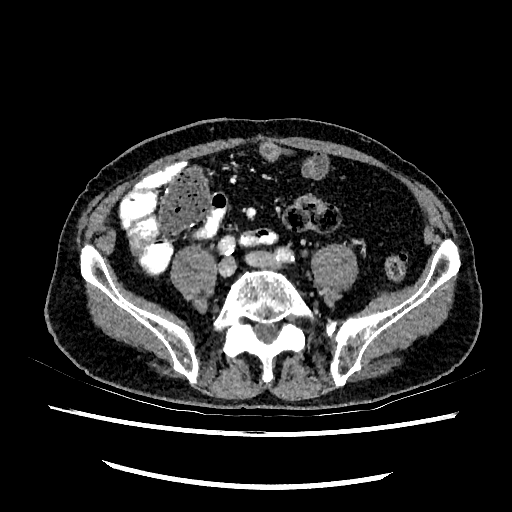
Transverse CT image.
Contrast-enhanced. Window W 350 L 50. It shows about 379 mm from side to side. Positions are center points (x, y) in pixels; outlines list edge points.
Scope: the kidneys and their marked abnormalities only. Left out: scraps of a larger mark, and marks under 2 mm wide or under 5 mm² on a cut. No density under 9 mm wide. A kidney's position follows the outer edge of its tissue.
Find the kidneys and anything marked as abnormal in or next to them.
No kidney is on this slice, which lies about 6 cm below the level of the kidneys.